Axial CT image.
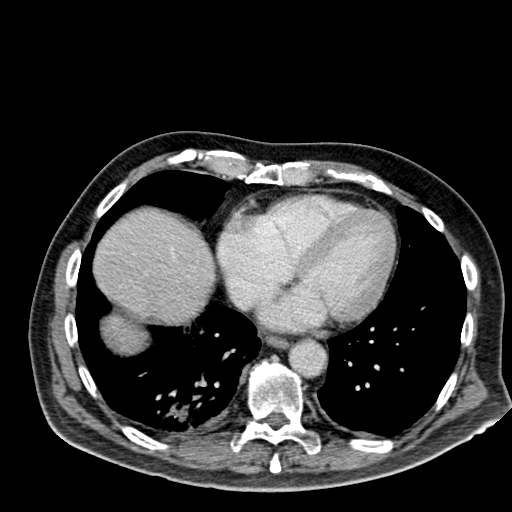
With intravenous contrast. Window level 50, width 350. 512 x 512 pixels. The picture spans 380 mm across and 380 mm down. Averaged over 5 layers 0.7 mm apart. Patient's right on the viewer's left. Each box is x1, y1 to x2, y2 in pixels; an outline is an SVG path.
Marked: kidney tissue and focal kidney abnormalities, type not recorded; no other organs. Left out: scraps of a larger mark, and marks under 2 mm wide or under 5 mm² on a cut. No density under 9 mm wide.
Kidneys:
The slice lies above the level of the kidney, by about 9 cm; no kidney tissue is cut.